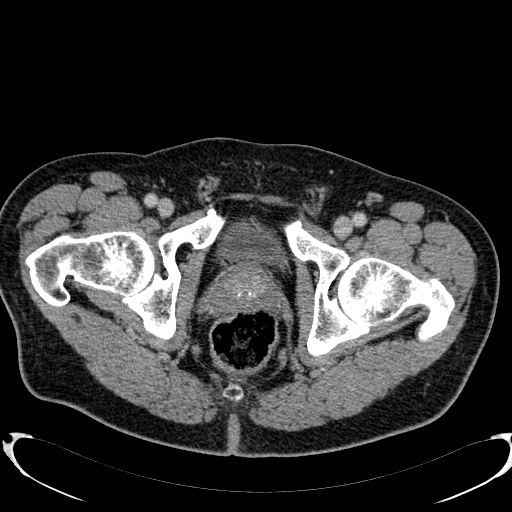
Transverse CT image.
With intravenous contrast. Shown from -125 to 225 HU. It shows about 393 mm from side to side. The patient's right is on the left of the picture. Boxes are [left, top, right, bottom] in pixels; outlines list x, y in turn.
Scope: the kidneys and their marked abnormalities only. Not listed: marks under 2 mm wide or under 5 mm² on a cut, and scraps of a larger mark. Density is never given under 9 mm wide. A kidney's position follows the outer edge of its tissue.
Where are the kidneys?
No kidney is on this slice, which lies about 18 cm below the level of the kidneys.
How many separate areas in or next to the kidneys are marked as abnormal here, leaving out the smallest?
None.